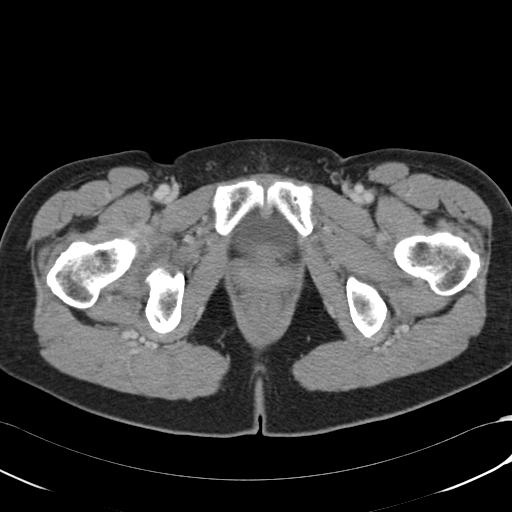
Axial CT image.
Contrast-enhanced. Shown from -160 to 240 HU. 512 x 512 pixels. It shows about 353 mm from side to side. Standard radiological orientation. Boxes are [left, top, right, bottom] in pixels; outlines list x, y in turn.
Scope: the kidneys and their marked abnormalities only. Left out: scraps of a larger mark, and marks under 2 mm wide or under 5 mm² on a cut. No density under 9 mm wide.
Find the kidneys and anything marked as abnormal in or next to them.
This slice is roughly 19 cm below the level of the kidneys and shows no kidney.